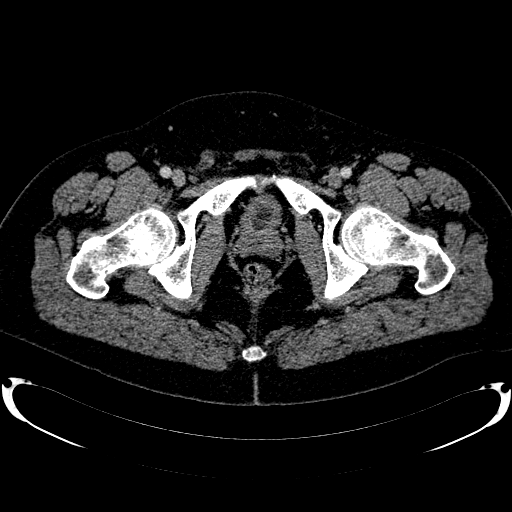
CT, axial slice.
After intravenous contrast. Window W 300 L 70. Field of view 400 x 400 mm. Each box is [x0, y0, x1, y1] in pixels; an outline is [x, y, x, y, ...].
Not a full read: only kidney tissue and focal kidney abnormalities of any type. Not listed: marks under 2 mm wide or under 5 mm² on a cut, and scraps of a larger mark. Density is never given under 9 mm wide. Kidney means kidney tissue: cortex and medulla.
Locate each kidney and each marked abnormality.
No kidney is on this slice, which lies roughly 20 cm below the level of the kidneys.